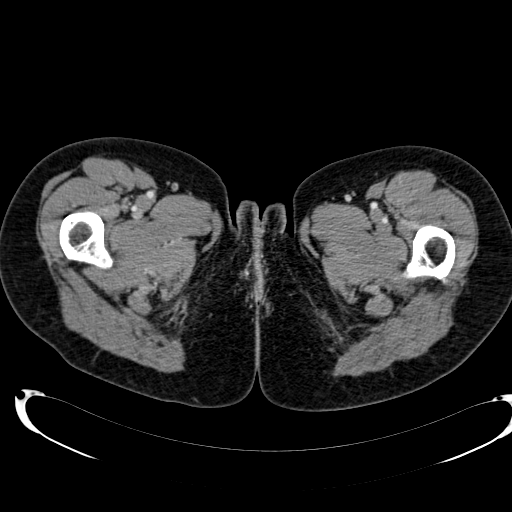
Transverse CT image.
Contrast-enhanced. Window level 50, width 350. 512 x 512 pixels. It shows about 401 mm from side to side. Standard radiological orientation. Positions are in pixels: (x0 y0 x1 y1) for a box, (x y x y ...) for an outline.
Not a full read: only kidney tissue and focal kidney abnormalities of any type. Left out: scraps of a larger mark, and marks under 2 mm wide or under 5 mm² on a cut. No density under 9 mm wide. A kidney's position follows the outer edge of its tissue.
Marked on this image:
No kidney is on this slice, which lies about 21 cm below the level of the kidneys.